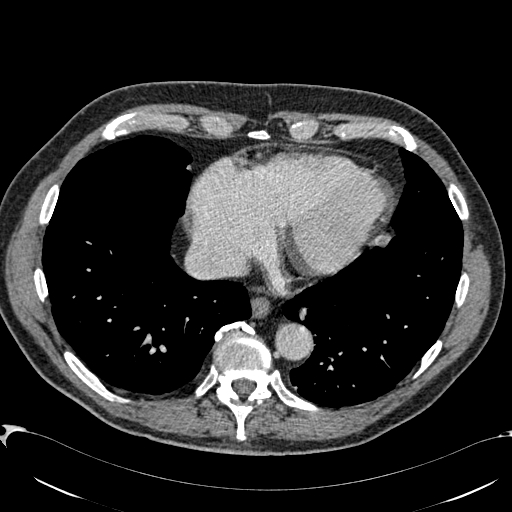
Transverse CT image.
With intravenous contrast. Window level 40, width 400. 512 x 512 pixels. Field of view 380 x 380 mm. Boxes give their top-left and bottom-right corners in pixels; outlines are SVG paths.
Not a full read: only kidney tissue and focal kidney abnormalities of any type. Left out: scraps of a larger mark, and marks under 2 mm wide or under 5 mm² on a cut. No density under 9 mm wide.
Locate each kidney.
This slice is about 8 cm above the level of the kidney and shows no kidney.
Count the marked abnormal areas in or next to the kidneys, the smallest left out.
None.